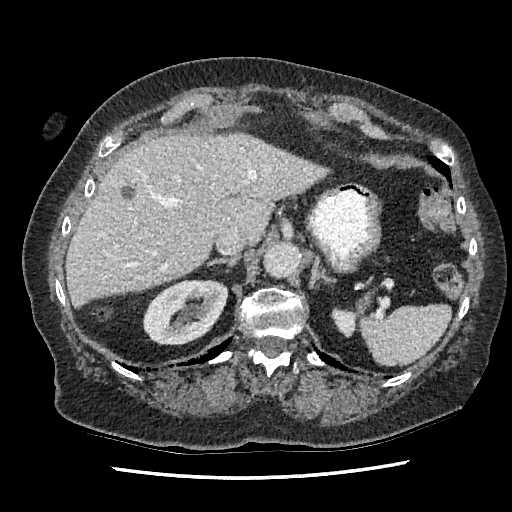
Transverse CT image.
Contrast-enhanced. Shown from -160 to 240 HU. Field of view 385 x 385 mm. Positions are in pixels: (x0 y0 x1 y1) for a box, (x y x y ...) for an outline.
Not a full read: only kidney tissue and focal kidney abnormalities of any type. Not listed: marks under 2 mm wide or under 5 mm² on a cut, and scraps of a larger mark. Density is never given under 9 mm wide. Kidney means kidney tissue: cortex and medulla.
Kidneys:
Right kidney tissue: outline (188 281 216 281 222 283 228 290 227 302 224 305 223 312 213 326 205 334 185 344 162 344 151 340 144 331 144 318 146 311 152 302 164 291 179 283). Left kidney tissue: outline (334 310 353 312 356 315 357 322 355 325 354 335 351 338 346 338 338 329 335 323 335 320 332 317 332 312), at the level of its upper pole.
No focal abnormality is marked in either kidney on this image.